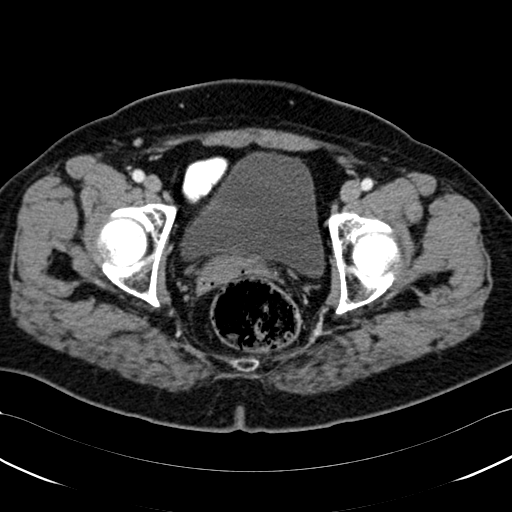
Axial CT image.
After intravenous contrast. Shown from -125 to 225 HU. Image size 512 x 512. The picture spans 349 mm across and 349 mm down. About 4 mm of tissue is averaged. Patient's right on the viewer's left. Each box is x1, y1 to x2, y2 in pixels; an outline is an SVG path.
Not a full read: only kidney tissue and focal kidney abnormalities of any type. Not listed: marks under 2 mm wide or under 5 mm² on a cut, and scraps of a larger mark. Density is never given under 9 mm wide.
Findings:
No kidney is on this slice, which lies about 15 cm below the level of the kidneys.